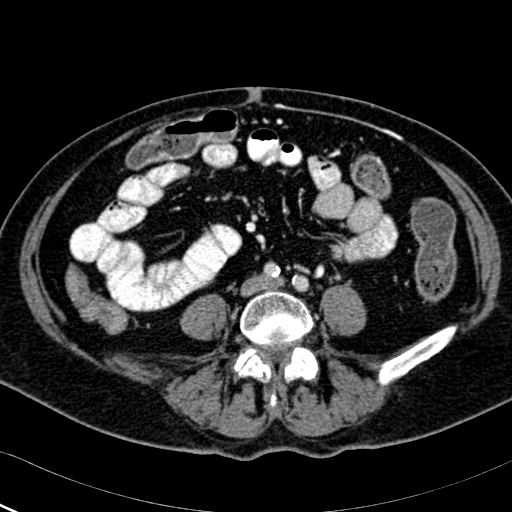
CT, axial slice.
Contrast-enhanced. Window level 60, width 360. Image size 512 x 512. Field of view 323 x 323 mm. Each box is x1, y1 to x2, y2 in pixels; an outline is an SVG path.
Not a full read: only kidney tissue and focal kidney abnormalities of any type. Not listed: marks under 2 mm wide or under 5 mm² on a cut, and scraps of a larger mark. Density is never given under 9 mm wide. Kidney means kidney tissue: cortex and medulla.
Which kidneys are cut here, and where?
This slice is less than 3 cm below the level of the kidneys and shows no kidney.
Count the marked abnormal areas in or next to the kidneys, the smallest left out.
None.